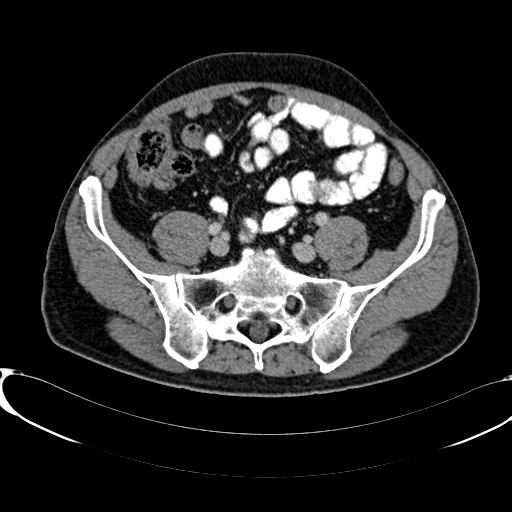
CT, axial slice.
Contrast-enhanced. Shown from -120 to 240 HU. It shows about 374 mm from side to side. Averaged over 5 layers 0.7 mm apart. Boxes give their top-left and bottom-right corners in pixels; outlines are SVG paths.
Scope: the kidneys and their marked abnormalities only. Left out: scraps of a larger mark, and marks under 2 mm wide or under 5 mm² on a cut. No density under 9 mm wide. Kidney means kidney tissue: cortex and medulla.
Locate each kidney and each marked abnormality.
The slice lies below the level of the kidneys, by about 8 cm; no kidney tissue is cut.